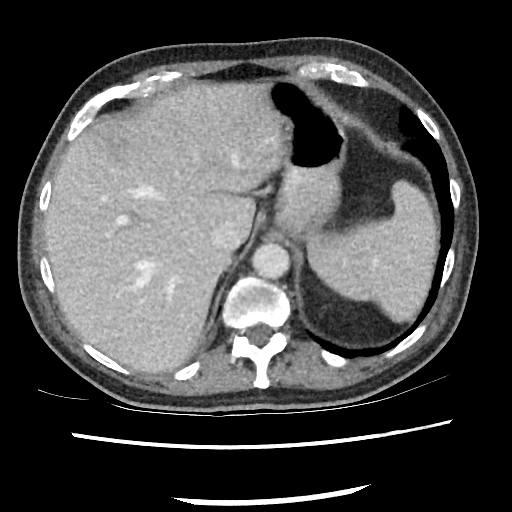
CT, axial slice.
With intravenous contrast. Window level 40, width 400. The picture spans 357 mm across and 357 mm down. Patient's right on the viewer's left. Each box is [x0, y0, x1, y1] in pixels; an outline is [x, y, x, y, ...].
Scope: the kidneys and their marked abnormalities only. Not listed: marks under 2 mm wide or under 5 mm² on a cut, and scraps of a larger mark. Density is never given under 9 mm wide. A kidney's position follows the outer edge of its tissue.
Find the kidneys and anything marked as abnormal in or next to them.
This slice is less than 3 cm above the level of the kidneys and shows no kidney.